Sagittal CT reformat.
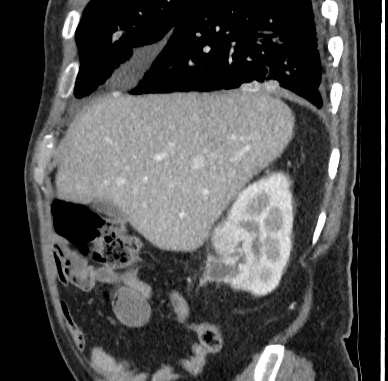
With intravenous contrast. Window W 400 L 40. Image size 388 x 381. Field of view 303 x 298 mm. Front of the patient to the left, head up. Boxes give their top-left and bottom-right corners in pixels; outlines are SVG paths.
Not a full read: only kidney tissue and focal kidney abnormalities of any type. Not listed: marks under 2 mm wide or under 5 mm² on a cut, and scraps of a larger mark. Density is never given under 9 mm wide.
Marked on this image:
Right kidney tissue: outline M271 174H282L290 182L289 189L292 195L293 202L291 250L278 286L271 292L263 295H256L244 289H236L225 282V278L235 276L239 273L240 272L238 269V264L243 263L244 259L248 257L243 253L237 251L231 253L229 255L231 257L239 258L235 265H228L217 261H210L208 263L210 268L207 269L206 261L212 248L213 233L216 227L229 214V211L239 194L249 185Z.
The right kidney has a lesion of 35 by 21 mm, anterior lower pole, outline M237 251H240L248 256L244 260V263H241L238 265V268L240 270V273L236 276L228 277L222 282H211L210 281L211 279L209 277L210 266L208 262L209 261H218L221 263H226L229 265H234L239 259L237 257H230L229 254Z; attenuation near 30 HU, hypodense to the adjacent parenchyma (125 HU).